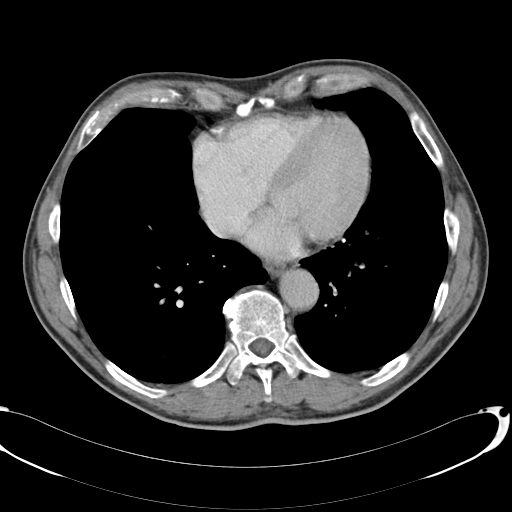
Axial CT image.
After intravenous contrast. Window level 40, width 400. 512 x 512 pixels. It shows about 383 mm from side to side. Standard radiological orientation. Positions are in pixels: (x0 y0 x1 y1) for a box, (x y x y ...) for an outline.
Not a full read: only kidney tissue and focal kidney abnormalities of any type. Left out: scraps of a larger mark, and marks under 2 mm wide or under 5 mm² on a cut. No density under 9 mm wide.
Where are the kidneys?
No kidney is on this slice, which lies roughly 9 cm above the level of the kidneys.
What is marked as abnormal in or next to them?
None.